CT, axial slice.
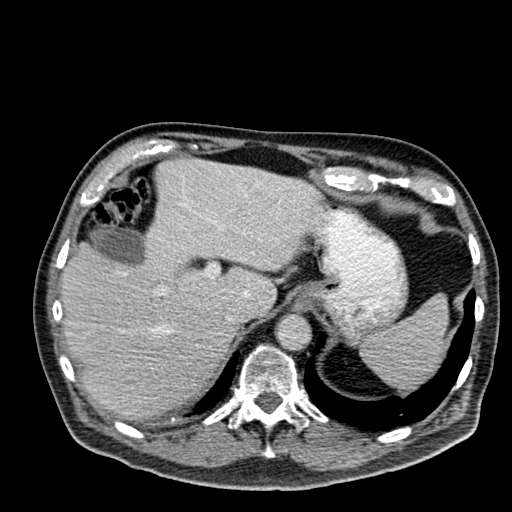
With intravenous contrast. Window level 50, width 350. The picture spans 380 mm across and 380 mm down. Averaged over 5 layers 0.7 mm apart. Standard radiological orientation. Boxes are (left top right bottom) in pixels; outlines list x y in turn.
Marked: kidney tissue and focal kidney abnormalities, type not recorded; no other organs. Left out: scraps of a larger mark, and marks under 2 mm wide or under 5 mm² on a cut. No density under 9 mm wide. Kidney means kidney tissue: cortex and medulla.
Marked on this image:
This slice is about 3 cm above the level of the kidney and shows no kidney.